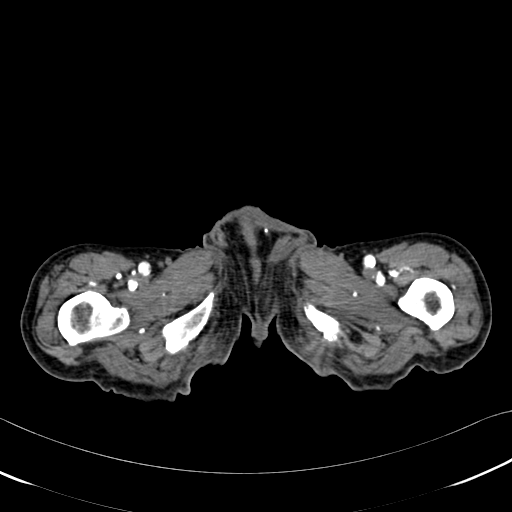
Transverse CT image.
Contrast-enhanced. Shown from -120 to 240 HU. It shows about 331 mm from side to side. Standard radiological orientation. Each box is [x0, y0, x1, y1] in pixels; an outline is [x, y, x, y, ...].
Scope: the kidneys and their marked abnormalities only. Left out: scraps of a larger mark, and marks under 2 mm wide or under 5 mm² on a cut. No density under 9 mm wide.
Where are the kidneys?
No kidney is on this slice, which lies about 26 cm below the level of the kidneys.
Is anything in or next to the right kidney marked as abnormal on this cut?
No.
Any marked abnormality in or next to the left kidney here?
No.